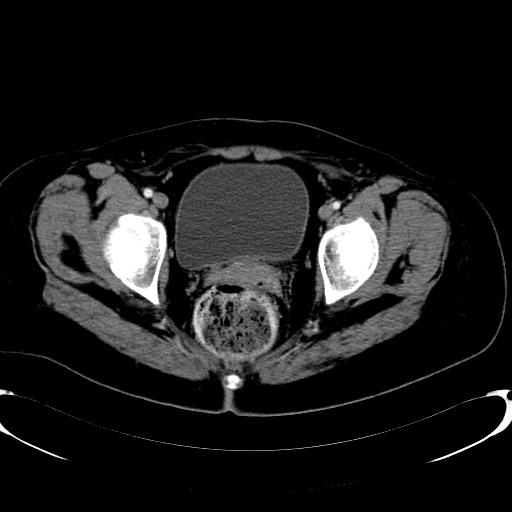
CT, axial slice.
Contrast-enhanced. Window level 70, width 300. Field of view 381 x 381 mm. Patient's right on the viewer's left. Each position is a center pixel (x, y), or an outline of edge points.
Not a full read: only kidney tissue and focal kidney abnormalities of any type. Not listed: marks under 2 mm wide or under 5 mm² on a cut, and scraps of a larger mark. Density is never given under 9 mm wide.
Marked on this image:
The slice lies below the level of the kidneys, by roughly 15 cm; no kidney tissue is cut.